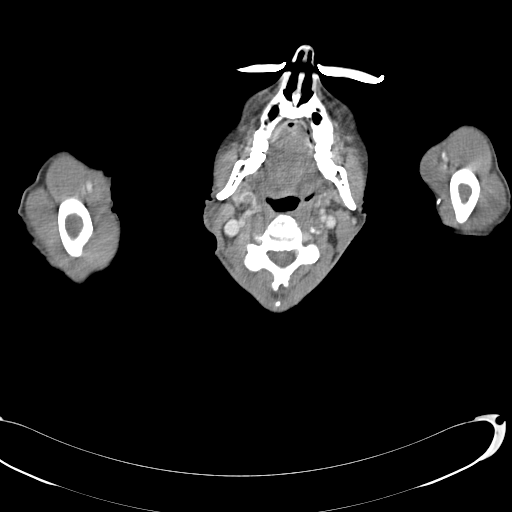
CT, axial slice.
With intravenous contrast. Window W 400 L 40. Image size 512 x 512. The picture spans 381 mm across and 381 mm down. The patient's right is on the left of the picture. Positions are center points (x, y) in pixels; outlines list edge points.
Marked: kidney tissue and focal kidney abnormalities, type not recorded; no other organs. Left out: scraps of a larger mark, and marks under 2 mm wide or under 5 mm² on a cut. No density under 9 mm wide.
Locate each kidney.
No kidney is on this slice, which lies roughly 40 cm above the level of the kidney.
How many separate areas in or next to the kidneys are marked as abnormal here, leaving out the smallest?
None.